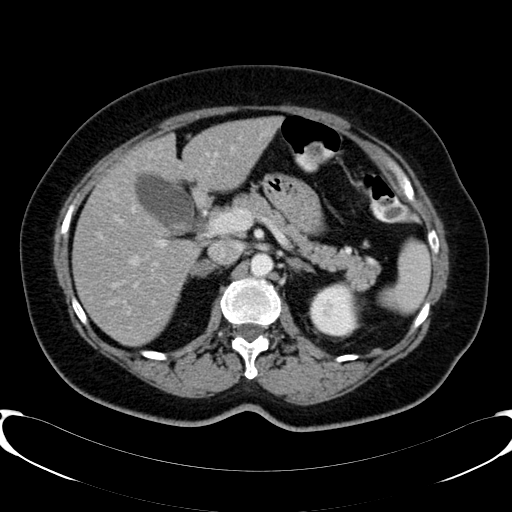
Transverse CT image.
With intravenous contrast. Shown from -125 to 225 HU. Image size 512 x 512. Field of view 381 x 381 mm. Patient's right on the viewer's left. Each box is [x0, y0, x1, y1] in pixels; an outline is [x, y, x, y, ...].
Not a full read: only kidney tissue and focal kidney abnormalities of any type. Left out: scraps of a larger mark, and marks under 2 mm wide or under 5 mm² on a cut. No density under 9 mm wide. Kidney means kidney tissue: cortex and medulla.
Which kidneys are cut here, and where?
No right kidney on this image. The left renal parenchyma is at [308, 283, 358, 338]; the slice crosses its upper pole.
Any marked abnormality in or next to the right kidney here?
No.
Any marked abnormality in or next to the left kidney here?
No. No focal abnormality is recorded in the left kidney on this cut.